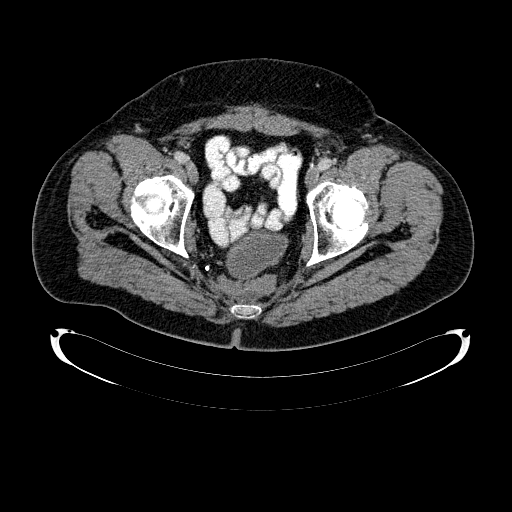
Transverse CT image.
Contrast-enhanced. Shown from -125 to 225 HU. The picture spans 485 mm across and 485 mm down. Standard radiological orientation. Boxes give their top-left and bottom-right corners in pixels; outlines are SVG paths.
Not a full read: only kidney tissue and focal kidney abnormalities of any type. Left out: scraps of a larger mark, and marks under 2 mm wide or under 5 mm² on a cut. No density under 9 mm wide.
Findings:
This slice is about 14 cm below the level of the kidneys and shows no kidney.